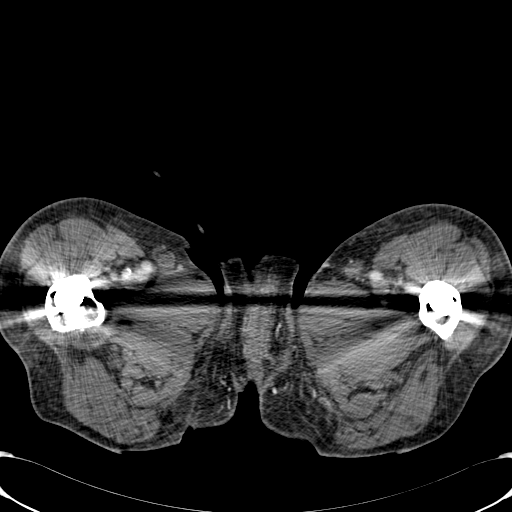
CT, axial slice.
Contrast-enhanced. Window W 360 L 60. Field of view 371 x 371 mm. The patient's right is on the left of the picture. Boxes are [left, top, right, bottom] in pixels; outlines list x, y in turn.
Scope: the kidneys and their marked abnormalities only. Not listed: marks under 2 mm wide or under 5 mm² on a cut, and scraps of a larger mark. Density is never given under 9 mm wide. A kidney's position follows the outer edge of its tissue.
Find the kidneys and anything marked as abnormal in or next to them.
No kidney is on this slice, which lies roughly 23 cm below the level of the kidneys.